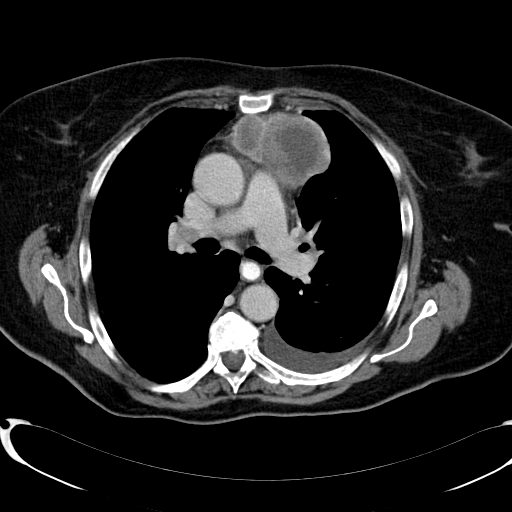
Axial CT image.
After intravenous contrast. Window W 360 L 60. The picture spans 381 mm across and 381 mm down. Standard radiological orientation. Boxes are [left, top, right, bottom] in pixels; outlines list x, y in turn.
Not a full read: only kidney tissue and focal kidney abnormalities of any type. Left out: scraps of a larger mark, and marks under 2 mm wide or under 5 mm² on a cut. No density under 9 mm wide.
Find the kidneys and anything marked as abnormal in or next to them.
The slice lies above the level of the kidneys, by roughly 14 cm; no kidney tissue is cut.